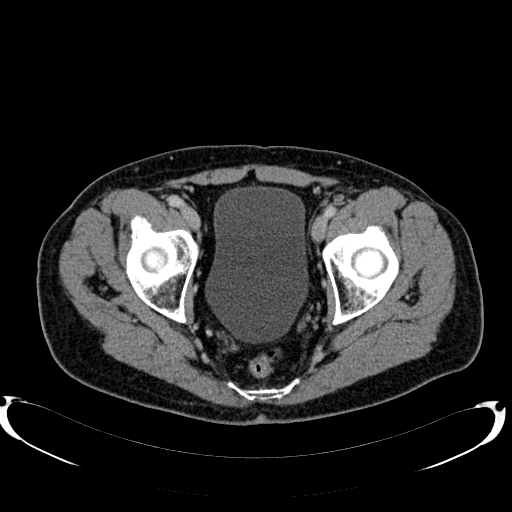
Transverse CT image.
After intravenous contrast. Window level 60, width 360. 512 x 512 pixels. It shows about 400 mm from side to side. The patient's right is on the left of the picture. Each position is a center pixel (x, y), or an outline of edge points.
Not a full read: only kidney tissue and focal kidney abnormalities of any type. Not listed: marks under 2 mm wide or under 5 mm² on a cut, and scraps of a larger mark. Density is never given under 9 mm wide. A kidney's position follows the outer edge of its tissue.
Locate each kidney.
The slice lies below the level of the kidneys, by roughly 15 cm; no kidney tissue is cut.
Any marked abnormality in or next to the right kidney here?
No.
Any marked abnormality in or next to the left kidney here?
No.